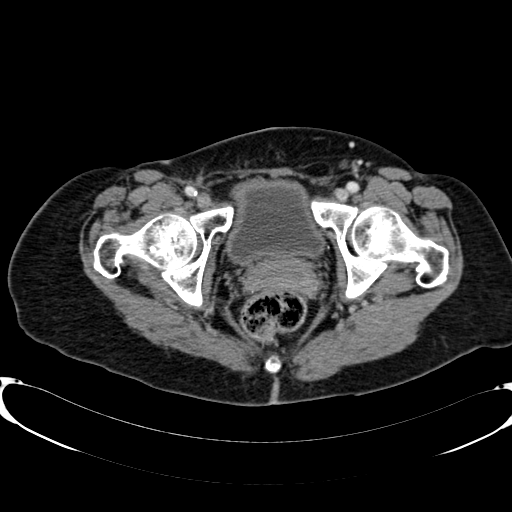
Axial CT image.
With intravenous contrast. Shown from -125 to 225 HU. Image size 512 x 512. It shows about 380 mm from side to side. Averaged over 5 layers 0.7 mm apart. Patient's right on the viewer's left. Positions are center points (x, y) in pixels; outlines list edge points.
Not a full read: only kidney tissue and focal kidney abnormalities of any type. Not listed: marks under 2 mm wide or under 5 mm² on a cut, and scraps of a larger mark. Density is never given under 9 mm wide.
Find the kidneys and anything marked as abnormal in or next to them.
No kidney is on this slice, which lies roughly 16 cm below the level of the kidneys.